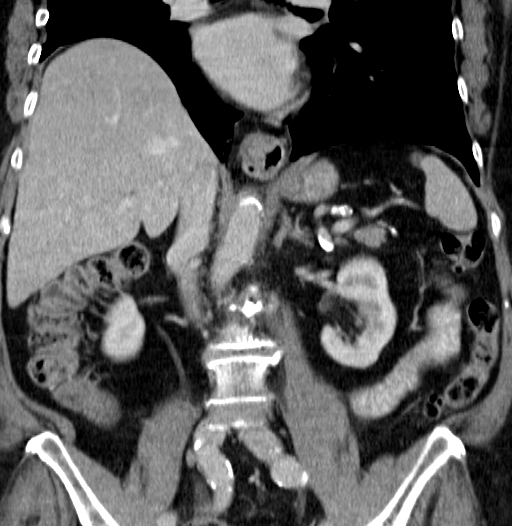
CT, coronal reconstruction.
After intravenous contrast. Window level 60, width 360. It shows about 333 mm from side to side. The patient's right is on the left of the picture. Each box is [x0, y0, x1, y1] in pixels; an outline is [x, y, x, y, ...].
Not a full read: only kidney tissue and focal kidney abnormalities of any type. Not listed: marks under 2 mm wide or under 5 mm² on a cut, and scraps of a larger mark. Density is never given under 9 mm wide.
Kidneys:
The right renal parenchyma is at [101, 294, 146, 363]. Left kidney tissue: [319, 255, 398, 371].
No focal abnormality is marked in either kidney on this image.